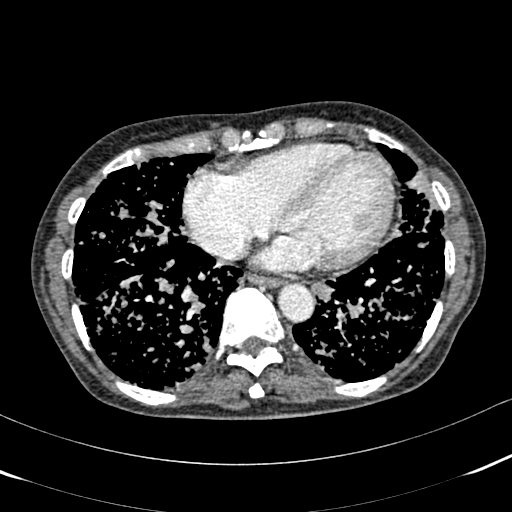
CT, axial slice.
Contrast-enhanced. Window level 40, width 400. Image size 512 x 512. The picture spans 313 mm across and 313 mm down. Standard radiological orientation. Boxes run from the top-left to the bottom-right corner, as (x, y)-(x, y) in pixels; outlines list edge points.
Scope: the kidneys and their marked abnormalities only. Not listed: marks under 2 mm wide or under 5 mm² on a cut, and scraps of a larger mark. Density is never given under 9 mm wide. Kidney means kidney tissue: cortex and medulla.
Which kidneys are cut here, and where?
This slice is roughly 6 cm above the level of the kidneys and shows no kidney.
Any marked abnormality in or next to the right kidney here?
No.
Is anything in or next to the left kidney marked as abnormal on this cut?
No.